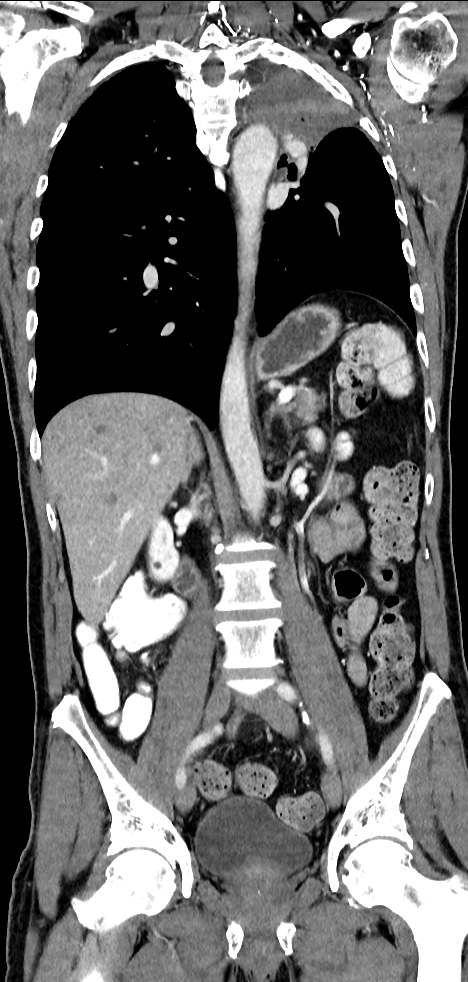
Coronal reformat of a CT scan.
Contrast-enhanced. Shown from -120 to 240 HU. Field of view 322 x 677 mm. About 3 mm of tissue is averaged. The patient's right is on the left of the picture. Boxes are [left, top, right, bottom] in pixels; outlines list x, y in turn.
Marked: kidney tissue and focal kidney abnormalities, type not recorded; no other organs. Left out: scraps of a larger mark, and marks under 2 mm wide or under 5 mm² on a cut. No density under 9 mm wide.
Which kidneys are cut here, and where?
Right kidney tissue: outline [159, 518, 166, 519, 172, 528, 173, 543, 178, 552, 178, 567, 175, 575, 171, 580, 166, 582, 159, 582, 153, 577, 148, 555, 149, 542, 153, 526, 156, 520]. No left kidney on this image.
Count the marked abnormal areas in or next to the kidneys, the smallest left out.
One.
- Focal lesion of the right kidney, lower third, 0.6 x 0.6 cm, at [152, 560, 163, 570].